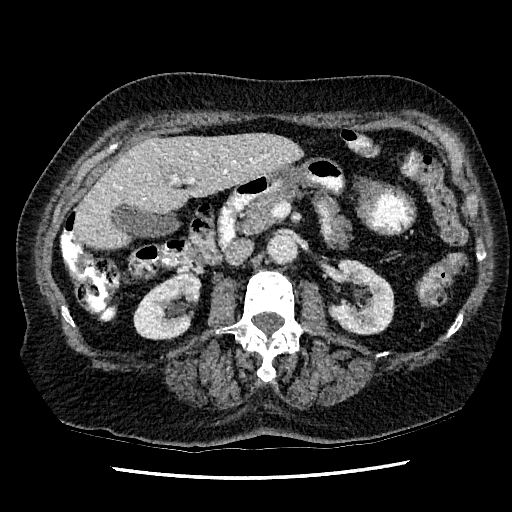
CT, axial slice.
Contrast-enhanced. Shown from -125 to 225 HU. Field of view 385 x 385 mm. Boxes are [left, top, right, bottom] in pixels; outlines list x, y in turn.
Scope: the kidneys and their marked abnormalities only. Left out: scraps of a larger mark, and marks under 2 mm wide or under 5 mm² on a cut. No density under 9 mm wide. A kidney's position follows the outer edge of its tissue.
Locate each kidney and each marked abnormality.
Right kidney tissue: [132, 270, 203, 341]. The left renal parenchyma is at [327, 258, 396, 337], at the level of its middle third.
No focal abnormality is marked in either kidney on this image.